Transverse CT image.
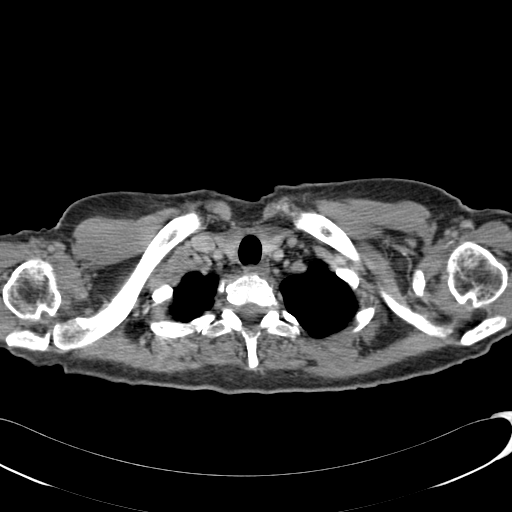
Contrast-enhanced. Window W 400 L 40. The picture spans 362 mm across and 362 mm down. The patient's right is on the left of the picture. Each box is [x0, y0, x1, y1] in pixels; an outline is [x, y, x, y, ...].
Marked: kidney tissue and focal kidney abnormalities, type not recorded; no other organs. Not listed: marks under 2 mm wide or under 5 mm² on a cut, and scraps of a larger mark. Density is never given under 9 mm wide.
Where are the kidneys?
This slice is about 21 cm above the level of the kidneys and shows no kidney.
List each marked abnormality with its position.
None.